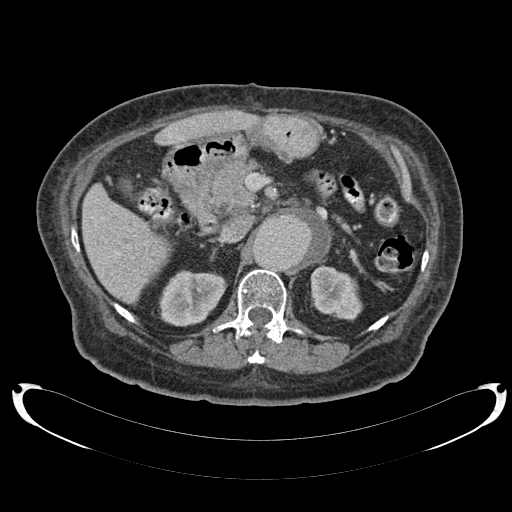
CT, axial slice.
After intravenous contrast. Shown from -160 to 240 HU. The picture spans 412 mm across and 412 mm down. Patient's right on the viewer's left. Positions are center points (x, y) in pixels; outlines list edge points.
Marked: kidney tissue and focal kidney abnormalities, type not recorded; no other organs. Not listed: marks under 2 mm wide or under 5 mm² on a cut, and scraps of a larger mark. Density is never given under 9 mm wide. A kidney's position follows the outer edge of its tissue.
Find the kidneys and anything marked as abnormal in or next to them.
Right kidney tissue: outline (180, 271) (189, 271) (192, 273) (210, 273) (211, 275) (219, 276) (224, 280) (222, 285) (226, 289) (216, 306) (208, 312) (208, 316) (204, 321) (186, 326) (174, 326) (165, 322) (162, 318) (160, 299) (162, 298) (164, 288) (167, 286) (170, 278); the slice crosses its upper pole. Left kidney tissue: outline (322, 266) (332, 267) (339, 272) (345, 273) (346, 275) (354, 278) (357, 282) (358, 295) (363, 303) (362, 312) (359, 314) (357, 318) (338, 318) (332, 316) (331, 314) (318, 311) (314, 306) (312, 298) (311, 276) (316, 268), cut through its upper pole.
| Finding | Site and notes | Size | Density | Location |
|---|---|---|---|---|
| lesion, right kidney | posteromedial part | 7 x 3 mm | - | center (211, 311) |
| lesion, right kidney | medial part | 5 x 5 mm | - | center (225, 285) |
No lesion is recorded in the left kidney on this cut.